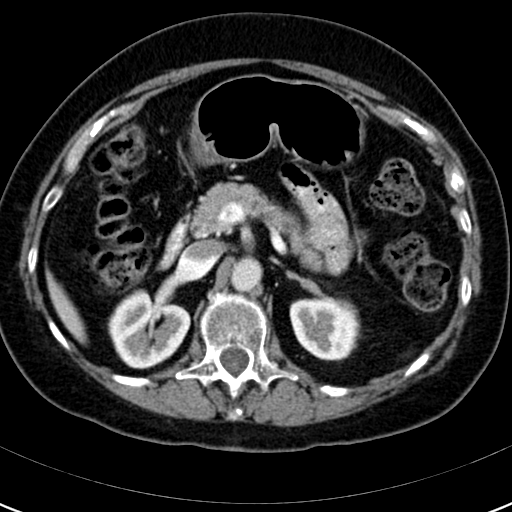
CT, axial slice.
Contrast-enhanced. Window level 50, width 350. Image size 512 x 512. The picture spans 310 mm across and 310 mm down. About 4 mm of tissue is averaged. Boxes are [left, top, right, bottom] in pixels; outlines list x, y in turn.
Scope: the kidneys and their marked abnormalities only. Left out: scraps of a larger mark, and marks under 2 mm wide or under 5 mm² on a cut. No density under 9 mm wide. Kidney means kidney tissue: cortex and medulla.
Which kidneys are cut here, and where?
Right kidney tissue: outline [139, 291, 146, 291, 149, 294, 150, 298, 149, 306, 151, 313, 146, 325, 146, 330, 149, 334, 153, 335, 158, 332, 164, 323, 164, 309, 170, 305, 177, 305, 177, 307, 182, 308, 188, 313, 191, 320, 189, 330, 184, 335, 179, 347, 166, 358, 162, 359, 155, 365, 147, 368, 132, 368, 126, 365, 123, 358, 119, 354, 119, 351, 117, 349, 115, 341, 112, 338, 110, 330, 110, 323, 118, 307, 126, 298]. Left kidney tissue: outline [306, 299, 318, 302, 338, 302, 353, 310, 356, 322, 356, 333, 351, 345, 351, 349, 341, 359, 325, 360, 312, 354, 305, 348, 297, 337, 295, 330, 291, 324, 290, 307, 292, 305, 292, 302, 295, 304, 300, 300]; the slice crosses its upper pole.
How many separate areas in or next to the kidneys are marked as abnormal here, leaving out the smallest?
None.
No focal abnormality is recorded in either kidney on this cut.